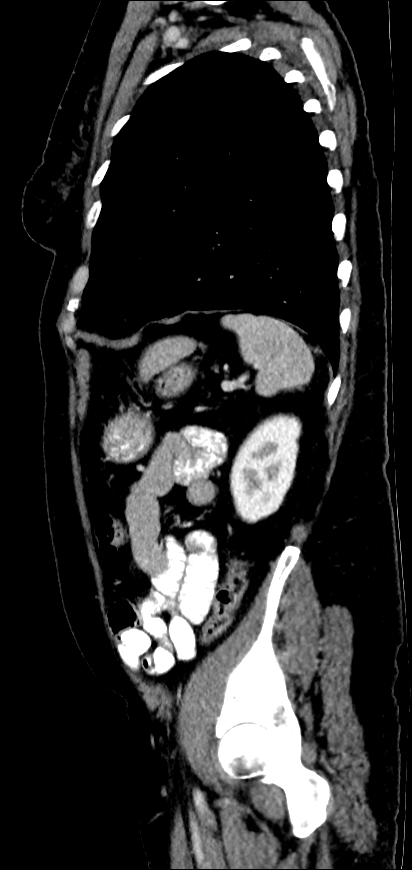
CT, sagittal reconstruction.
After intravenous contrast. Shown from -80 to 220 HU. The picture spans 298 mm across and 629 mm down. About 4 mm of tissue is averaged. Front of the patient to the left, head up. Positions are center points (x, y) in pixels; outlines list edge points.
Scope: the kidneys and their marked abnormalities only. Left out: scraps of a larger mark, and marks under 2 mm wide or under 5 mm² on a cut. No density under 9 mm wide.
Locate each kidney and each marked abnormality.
Left kidney tissue: outline (277, 416) (293, 418) (299, 425) (300, 435) (298, 437) (297, 450) (294, 456) (296, 461) (295, 469) (292, 475) (291, 482) (279, 508) (275, 512) (258, 521) (247, 522) (242, 519) (234, 506) (233, 491) (231, 487) (231, 476) (233, 467) (242, 446) (251, 433) (259, 428) (267, 420).
No lesion is recorded in the left kidney on this cut.